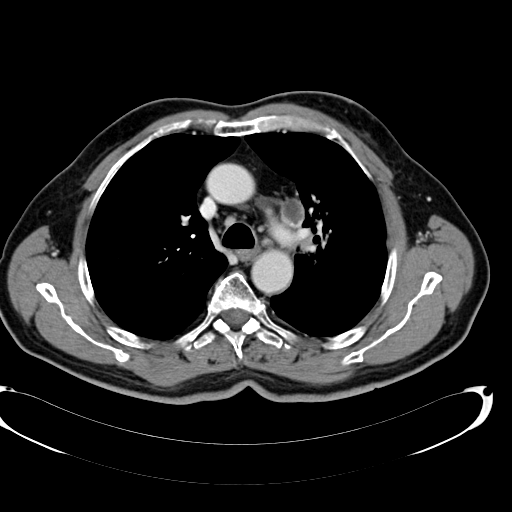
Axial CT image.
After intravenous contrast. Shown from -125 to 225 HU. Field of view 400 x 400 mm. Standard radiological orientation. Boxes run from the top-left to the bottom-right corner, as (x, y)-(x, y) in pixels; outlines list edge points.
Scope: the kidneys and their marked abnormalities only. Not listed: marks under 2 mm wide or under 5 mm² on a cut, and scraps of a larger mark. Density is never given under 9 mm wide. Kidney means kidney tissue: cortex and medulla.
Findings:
This slice is roughly 20 cm above the level of the kidney and shows no kidney.